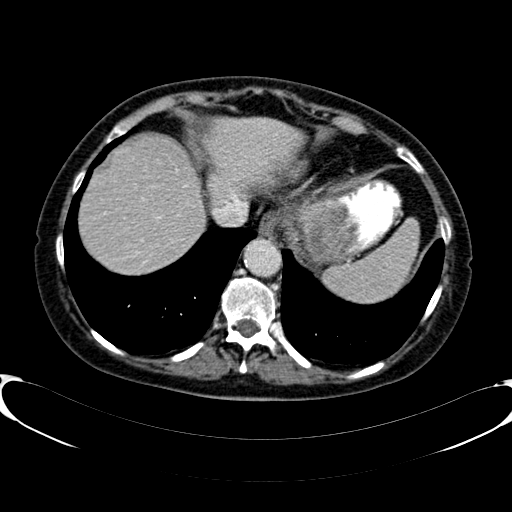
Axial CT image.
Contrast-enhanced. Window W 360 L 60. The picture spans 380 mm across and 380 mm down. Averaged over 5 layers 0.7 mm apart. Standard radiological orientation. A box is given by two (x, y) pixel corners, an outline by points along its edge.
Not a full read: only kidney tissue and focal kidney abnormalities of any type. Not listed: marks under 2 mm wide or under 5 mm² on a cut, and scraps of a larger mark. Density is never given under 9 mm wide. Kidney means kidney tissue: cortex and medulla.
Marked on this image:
This slice is roughly 8 cm above the level of the kidney and shows no kidney.